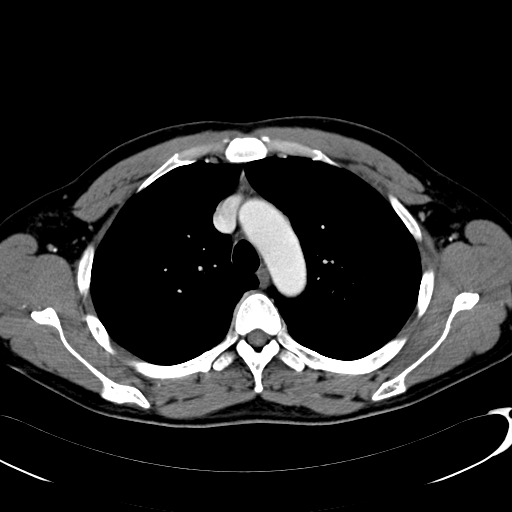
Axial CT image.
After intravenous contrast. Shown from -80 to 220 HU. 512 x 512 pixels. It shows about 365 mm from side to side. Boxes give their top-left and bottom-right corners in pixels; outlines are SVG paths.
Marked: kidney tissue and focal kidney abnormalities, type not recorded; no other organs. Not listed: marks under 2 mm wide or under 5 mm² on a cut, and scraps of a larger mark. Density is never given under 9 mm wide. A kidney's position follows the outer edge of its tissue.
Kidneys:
No kidney is on this slice, which lies about 21 cm above the level of the kidneys.